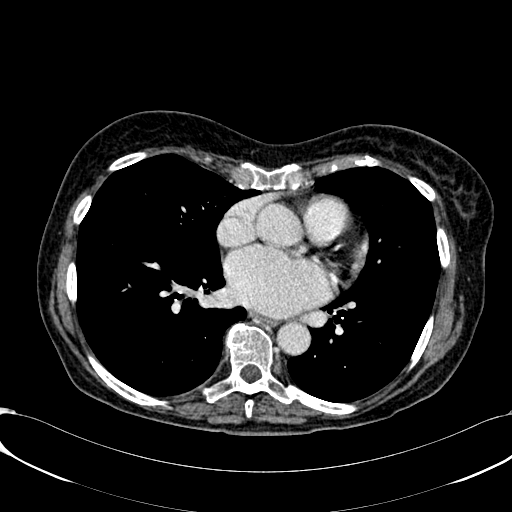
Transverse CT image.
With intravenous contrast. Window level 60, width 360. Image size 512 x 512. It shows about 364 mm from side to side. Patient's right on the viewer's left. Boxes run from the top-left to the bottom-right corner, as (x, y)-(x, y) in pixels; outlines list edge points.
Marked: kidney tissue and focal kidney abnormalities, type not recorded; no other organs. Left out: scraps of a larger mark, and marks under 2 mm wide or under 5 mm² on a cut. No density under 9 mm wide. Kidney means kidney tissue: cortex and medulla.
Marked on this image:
This slice is roughly 13 cm above the level of the kidneys and shows no kidney.